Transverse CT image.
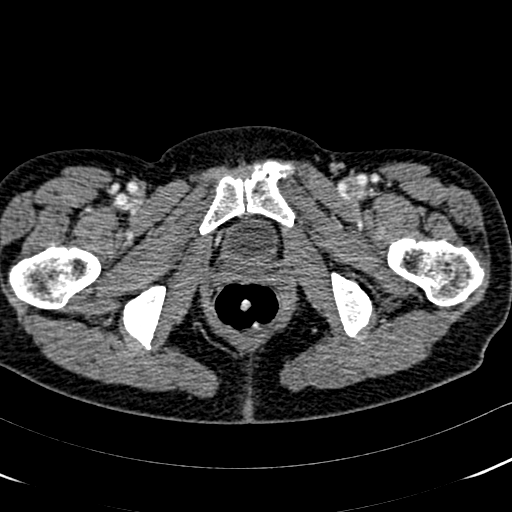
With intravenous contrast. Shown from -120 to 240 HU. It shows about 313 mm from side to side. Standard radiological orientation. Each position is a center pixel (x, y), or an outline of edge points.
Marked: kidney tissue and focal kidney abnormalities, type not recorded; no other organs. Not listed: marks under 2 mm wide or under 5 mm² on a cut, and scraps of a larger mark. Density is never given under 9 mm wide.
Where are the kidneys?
This slice is roughly 20 cm below the level of the kidneys and shows no kidney.
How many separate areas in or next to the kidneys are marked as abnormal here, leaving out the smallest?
None.